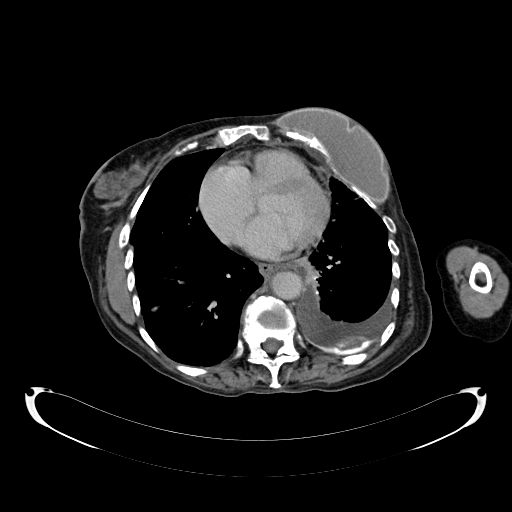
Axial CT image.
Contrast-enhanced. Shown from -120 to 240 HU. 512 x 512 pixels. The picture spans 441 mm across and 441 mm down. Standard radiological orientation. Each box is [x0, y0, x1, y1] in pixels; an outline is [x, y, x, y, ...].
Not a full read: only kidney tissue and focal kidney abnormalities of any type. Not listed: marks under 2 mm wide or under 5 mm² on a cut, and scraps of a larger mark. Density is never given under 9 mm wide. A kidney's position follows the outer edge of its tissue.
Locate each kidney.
This slice is about 6 cm above the level of the kidneys and shows no kidney.
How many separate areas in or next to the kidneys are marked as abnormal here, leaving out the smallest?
None.